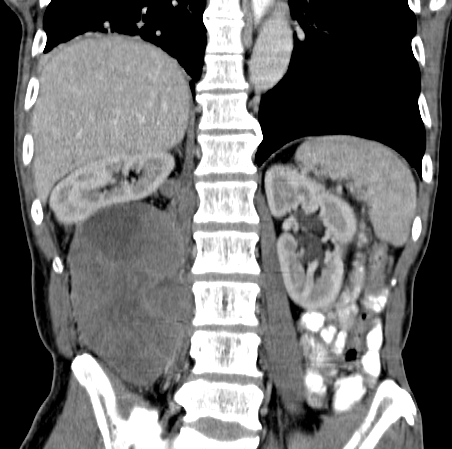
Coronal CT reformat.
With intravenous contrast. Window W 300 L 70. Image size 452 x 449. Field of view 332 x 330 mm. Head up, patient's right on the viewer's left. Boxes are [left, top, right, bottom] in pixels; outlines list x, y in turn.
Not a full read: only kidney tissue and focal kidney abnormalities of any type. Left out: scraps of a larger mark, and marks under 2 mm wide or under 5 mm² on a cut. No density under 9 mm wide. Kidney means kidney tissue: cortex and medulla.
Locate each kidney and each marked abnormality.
Right kidney tissue: [48, 148, 177, 226]. The left renal parenchyma is at [263, 163, 357, 314].
No lesion is recorded in either kidney on this cut.